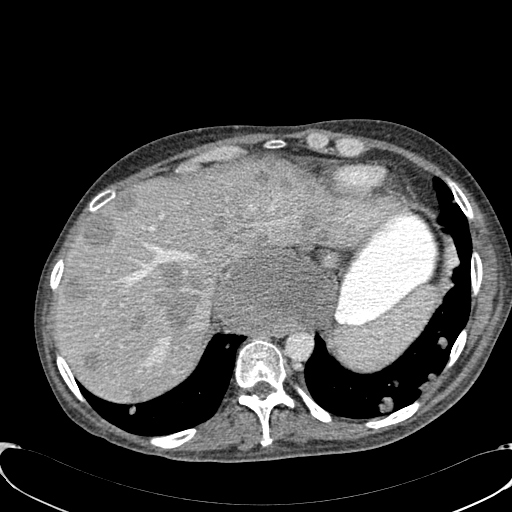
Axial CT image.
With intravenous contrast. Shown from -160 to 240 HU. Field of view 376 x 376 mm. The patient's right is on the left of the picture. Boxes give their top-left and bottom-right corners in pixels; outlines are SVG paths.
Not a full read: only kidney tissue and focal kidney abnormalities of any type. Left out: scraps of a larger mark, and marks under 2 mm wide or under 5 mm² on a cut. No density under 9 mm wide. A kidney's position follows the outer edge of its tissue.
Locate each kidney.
The slice lies above the level of the kidneys, by roughly 5 cm; no kidney tissue is cut.
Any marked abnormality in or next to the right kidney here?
No.
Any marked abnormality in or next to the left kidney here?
No.